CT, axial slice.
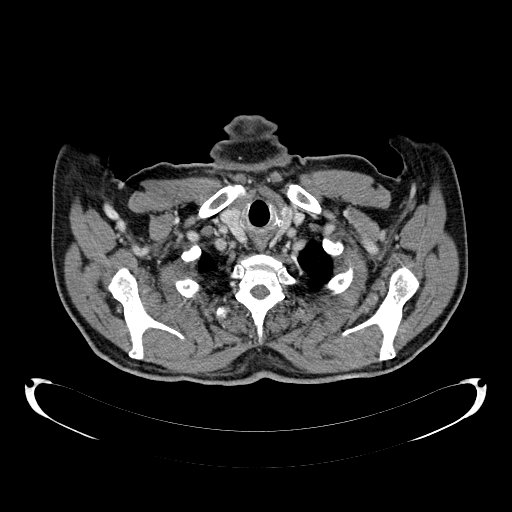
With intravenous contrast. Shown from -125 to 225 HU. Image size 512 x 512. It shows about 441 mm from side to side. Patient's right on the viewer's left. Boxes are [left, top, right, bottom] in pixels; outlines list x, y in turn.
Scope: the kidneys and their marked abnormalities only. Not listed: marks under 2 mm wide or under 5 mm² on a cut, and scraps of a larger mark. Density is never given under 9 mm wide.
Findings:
No kidney is on this slice, which lies roughly 26 cm above the level of the kidneys.